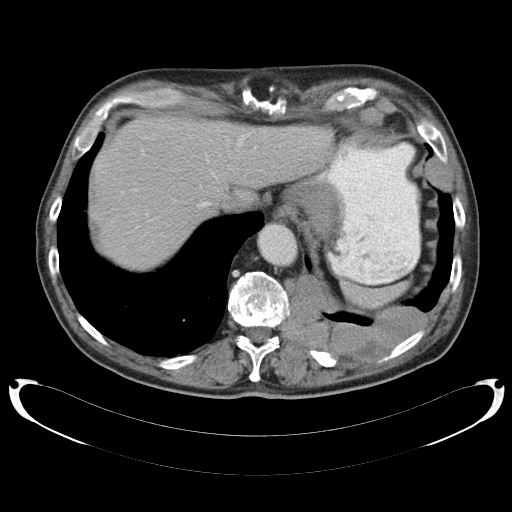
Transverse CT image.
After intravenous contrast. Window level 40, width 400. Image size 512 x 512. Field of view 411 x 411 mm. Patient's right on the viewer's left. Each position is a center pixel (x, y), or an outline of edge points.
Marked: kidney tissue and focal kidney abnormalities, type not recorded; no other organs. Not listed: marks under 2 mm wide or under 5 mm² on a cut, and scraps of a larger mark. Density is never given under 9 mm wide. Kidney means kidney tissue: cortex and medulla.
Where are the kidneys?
This slice is about 3 cm above the level of the kidneys and shows no kidney.
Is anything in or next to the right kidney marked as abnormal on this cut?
No.
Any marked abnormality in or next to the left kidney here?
No.